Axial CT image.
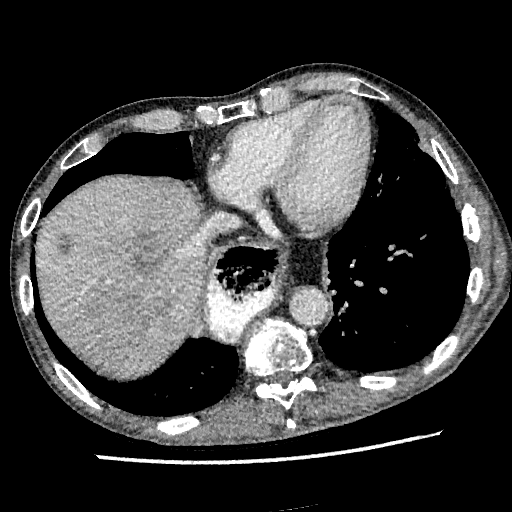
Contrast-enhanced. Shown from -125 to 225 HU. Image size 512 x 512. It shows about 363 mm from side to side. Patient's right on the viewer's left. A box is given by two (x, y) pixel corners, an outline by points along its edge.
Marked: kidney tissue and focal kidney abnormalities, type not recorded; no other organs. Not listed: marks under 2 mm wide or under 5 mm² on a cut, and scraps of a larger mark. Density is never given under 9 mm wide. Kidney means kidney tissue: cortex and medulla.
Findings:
The slice lies above the level of the kidneys, by roughly 3 cm; no kidney tissue is cut.